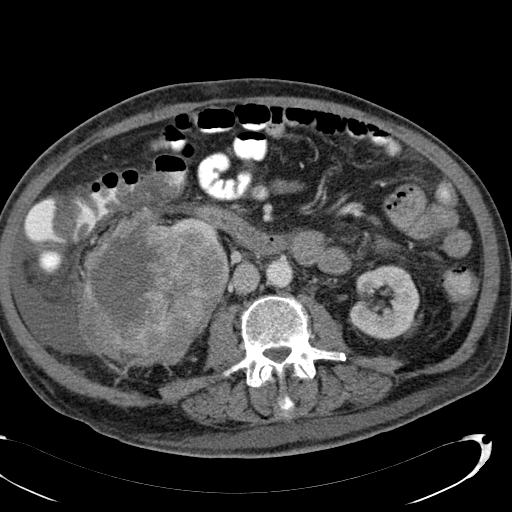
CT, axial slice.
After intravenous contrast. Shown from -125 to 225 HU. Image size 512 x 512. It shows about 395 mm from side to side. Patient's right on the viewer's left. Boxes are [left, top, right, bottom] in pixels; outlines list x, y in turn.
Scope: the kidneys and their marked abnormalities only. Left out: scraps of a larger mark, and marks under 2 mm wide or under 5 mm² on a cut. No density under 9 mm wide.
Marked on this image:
Right kidney tissue: in two parts, outline [101, 354, 106, 357, 109, 357, 117, 361, 119, 363, 141, 363, 142, 364, 152, 364, 152, 366, 151, 367, 129, 368, 128, 370, 122, 370, 112, 366] and [190, 293, 224, 346]. Left kidney tissue: outline [386, 266, 399, 267, 406, 271, 411, 276, 420, 298, 419, 307, 417, 308, 415, 315, 413, 316, 411, 327, 401, 336, 390, 338, 389, 340, 385, 340, 384, 338, 376, 338, 369, 336, 365, 332, 360, 331, 357, 327, 355, 327, 350, 319, 351, 308, 359, 300, 358, 293, 356, 292, 356, 281, 358, 280, 358, 277, 361, 276, 363, 273, 374, 271, 377, 268]; the slice crosses its lower pole.
- The right kidney has a focal lesion of 129 by 110 mm, outline [143, 209, 153, 210, 159, 216, 158, 222, 160, 226, 174, 225, 188, 220, 196, 220, 207, 225, 216, 234, 217, 240, 223, 248, 228, 261, 228, 273, 224, 286, 217, 301, 216, 307, 210, 315, 207, 323, 196, 337, 184, 357, 175, 362, 167, 364, 118, 363, 108, 357, 105, 357, 98, 351, 96, 351, 87, 340, 78, 319, 80, 295, 82, 291, 83, 271, 88, 254, 101, 236, 108, 230, 113, 228, 120, 219, 129, 218, 136, 215]; attenuation near 50 HU.
No focal abnormality is marked in the left kidney on this image.